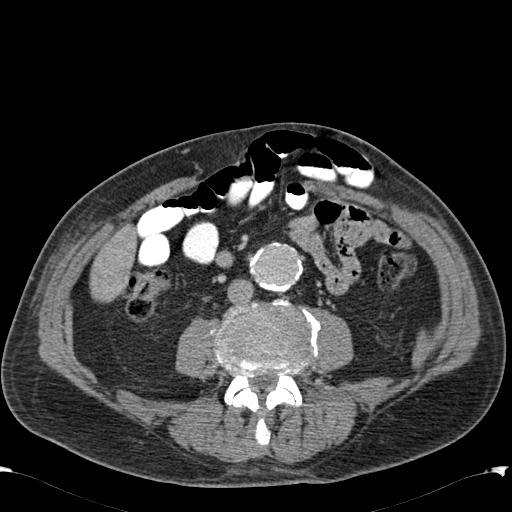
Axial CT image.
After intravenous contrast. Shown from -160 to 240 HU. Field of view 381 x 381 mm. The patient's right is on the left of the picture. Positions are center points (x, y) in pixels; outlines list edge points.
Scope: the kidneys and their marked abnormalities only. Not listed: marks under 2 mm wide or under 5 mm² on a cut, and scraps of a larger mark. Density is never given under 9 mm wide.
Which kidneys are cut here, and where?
This slice is less than 3 cm below the level of the kidneys and shows no kidney.
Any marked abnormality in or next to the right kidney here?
No.
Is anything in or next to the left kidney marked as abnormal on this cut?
No.